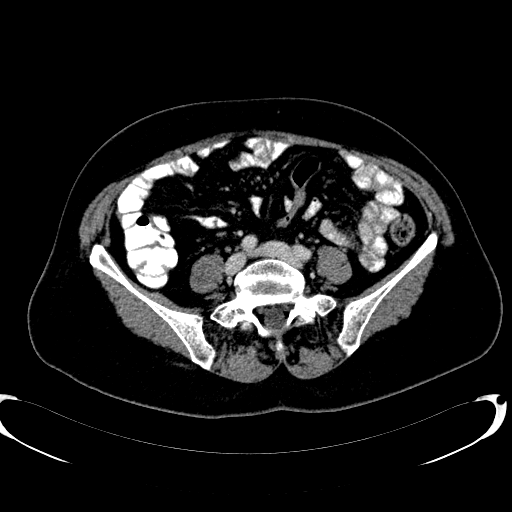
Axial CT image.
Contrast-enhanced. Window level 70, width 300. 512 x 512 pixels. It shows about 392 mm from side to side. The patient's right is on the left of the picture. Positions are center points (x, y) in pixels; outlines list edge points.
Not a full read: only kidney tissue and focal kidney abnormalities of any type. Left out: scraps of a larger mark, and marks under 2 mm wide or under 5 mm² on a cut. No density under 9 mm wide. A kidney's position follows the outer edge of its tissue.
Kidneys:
This slice is about 4 cm below the level of the kidneys and shows no kidney.